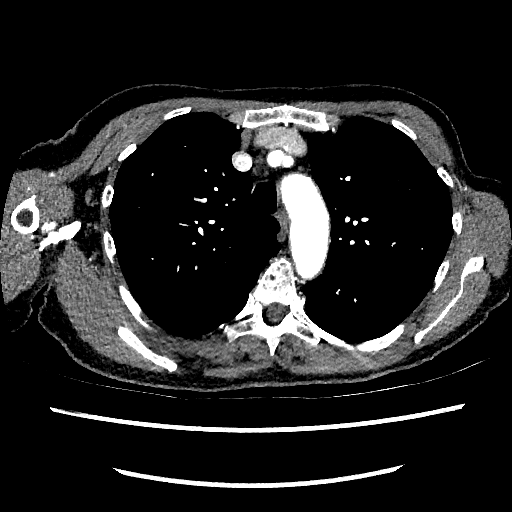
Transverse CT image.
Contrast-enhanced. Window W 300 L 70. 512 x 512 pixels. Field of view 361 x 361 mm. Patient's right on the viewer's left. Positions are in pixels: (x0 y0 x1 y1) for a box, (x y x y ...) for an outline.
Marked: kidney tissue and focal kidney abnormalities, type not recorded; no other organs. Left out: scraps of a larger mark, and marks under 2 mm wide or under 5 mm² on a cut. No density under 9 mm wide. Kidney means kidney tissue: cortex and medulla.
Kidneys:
No kidney is on this slice, which lies about 15 cm above the level of the kidneys.